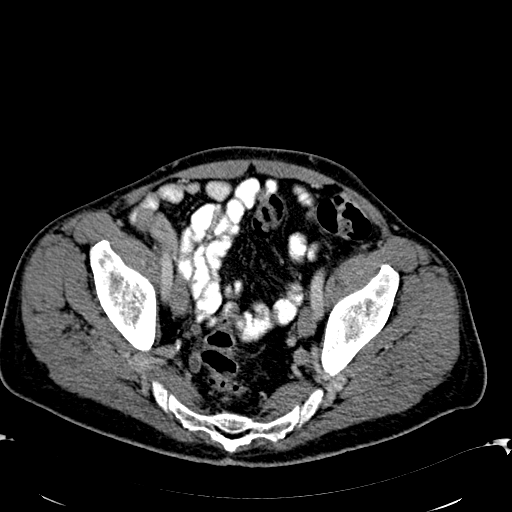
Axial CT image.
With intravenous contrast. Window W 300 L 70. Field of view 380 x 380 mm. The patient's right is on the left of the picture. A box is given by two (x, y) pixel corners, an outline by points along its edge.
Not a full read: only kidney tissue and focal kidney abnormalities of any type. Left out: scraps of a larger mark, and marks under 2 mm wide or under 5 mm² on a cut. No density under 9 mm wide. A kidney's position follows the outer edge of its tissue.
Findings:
No kidney is on this slice, which lies roughly 6 cm below the level of the kidneys.